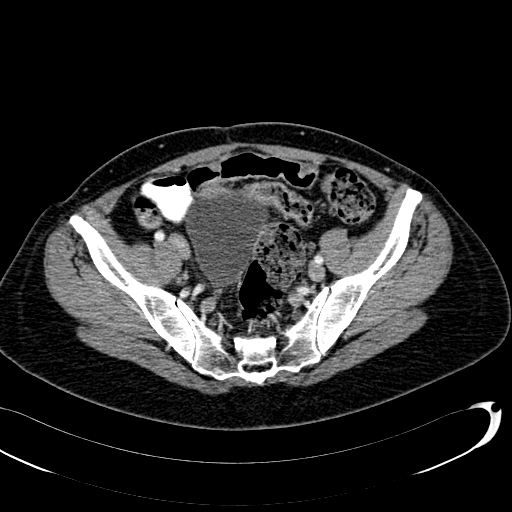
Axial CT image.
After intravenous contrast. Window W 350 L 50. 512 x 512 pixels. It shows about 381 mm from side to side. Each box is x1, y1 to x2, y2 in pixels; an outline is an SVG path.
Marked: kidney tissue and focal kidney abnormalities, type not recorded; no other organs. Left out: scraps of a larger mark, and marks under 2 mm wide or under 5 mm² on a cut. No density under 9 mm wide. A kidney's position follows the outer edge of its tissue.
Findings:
The slice lies below the level of the kidneys, by roughly 9 cm; no kidney tissue is cut.